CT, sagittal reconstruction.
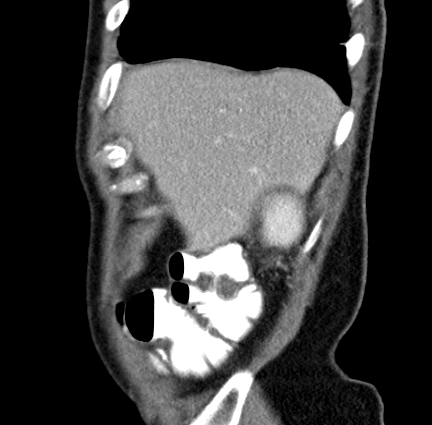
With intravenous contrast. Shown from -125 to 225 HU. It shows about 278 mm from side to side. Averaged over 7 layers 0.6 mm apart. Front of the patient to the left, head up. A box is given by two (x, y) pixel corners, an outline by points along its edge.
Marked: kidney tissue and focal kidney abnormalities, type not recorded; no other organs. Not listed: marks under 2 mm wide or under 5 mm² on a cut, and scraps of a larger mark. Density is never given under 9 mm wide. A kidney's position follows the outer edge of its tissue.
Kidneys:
Right kidney (260, 194)-(305, 248).